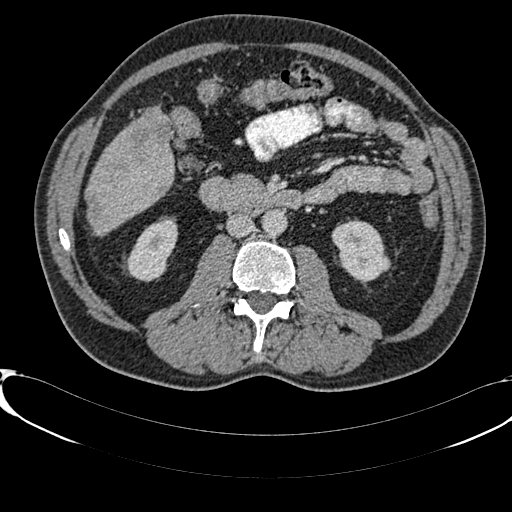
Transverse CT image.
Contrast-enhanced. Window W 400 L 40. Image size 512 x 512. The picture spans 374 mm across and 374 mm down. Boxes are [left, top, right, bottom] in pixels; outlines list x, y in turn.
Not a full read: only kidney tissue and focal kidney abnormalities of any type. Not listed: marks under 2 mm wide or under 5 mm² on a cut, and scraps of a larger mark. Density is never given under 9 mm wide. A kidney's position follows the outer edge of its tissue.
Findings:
Right kidney tissue: outline [163, 219, 174, 219, 177, 223, 177, 244, 175, 245, 172, 255, 168, 258, 168, 267, 162, 277, 156, 279, 155, 281, 141, 281, 140, 279, 137, 279, 130, 274, 129, 265, 127, 264, 127, 260, 129, 259, 131, 252, 133, 251, 134, 245, 136, 244, 140, 235, 153, 223, 159, 222], cut through its lower third. Left kidney tissue: outline [350, 220, 360, 220, 361, 222, 368, 223, 369, 225, 374, 227, 381, 235, 383, 247, 385, 248, 386, 254, 390, 257, 390, 260, 392, 261, 392, 268, 385, 274, 380, 275, 374, 281, 357, 281, 355, 278, 348, 274, 348, 272, 345, 271, 345, 269, 341, 266, 340, 252, 335, 246, 333, 238, 331, 235, 333, 234, 335, 227, 340, 225, 341, 223, 349, 222]; the slice crosses its lower third.
No focal abnormality is recorded in either kidney on this cut.